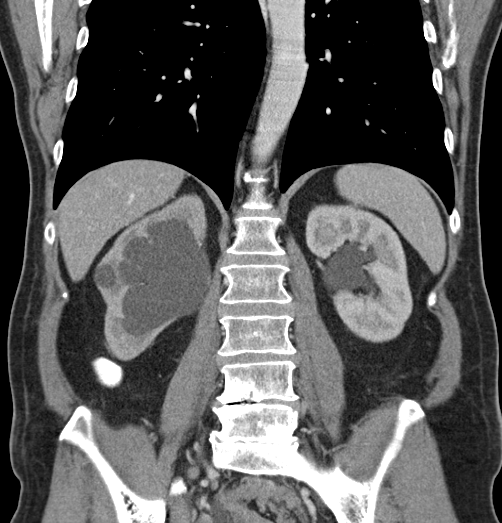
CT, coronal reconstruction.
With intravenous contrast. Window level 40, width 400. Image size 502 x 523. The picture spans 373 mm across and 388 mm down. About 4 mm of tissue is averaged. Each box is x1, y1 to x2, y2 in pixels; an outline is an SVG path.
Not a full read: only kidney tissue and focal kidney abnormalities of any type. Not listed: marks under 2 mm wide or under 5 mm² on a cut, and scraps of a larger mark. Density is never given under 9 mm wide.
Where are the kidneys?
Right kidney tissue: outline M185 194L197 196L201 200L206 226L204 234L197 236L195 231L190 229L185 223L181 221L175 219L166 220L150 228L145 235L136 240L126 250L122 257L118 268L120 274L126 281L129 290L120 306L121 313L117 321L128 331L135 334H142L145 331L154 329L162 324L167 325L143 352L134 358L122 359L114 353L107 342L105 335V317L108 306L98 290L99 286L108 289L112 288L116 284V273L115 270L109 264L99 267L98 264L108 253L115 241L126 228L150 214L167 207Z. Left kidney tissue: x1=304 y1=204 x2=415 y2=345.
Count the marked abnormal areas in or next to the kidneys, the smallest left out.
One.
Focal lesion of the right kidney, 19 mm, outline M105 264L112 265L116 271L117 284L116 286L111 289L97 286L95 281L96 268Z; about 5 HU inside, close to water in density.
No focal lesion is recorded in the left kidney on this cut.